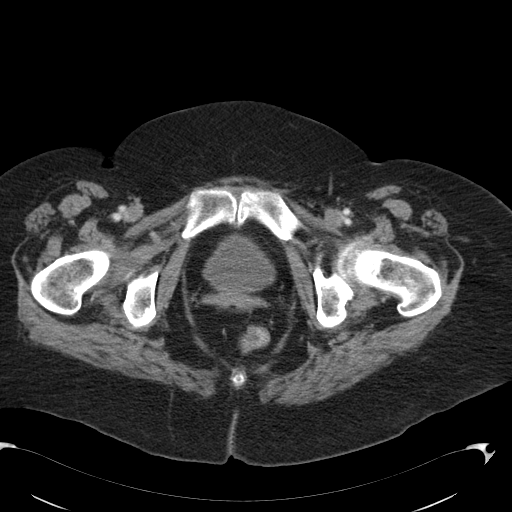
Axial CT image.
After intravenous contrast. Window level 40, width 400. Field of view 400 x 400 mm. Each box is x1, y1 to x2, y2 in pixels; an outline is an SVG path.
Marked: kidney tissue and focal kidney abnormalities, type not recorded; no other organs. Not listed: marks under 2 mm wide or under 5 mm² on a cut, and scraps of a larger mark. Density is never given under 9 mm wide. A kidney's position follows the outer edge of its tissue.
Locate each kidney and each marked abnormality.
The slice lies below the level of the kidneys, by roughly 20 cm; no kidney tissue is cut.